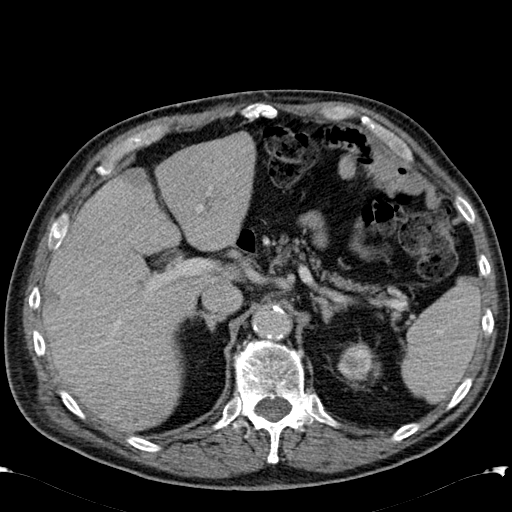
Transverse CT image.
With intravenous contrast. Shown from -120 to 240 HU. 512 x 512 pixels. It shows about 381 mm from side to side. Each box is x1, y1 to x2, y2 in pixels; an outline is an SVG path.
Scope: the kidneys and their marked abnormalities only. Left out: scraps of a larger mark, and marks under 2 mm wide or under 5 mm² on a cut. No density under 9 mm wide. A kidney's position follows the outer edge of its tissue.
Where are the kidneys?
The right kidney is not seen on this cut. Left kidney x1=336 y1=341 x2=375 y2=382; the slice crosses its upper third.
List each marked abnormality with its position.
The left kidney shows no marked abnormality here.